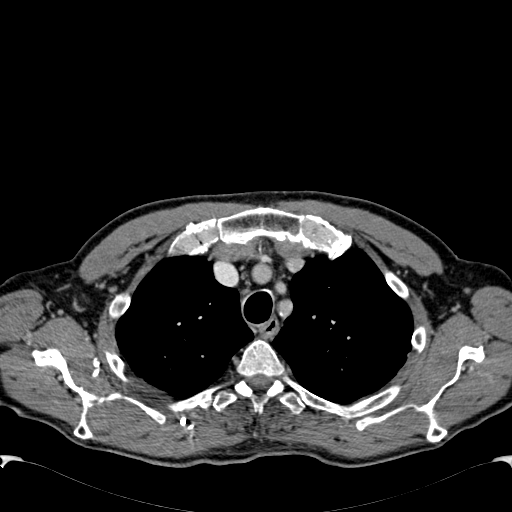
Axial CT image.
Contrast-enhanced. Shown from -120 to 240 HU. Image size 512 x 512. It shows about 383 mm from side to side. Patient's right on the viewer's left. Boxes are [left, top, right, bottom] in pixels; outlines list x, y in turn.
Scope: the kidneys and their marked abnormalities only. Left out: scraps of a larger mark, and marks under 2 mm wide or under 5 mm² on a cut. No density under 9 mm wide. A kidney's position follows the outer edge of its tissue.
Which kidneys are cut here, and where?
The slice lies above the level of the kidneys, by about 21 cm; no kidney tissue is cut.
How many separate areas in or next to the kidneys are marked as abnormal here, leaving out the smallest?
None.